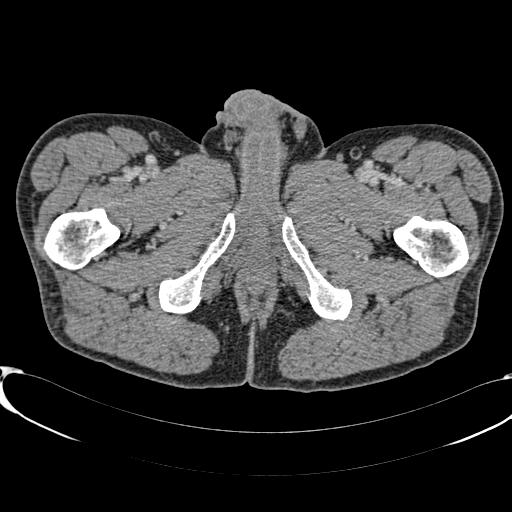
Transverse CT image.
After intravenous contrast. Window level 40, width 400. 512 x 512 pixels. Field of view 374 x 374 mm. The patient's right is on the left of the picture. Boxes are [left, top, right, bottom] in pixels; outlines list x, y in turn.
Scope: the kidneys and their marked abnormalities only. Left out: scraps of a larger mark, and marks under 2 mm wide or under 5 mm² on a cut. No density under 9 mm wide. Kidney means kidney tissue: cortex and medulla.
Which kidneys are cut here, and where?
No kidney is on this slice, which lies roughly 24 cm below the level of the kidneys.
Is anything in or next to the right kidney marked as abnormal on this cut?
No.
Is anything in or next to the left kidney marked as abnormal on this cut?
No.